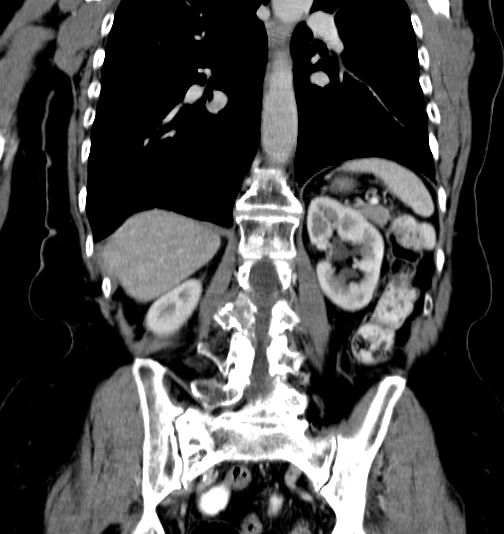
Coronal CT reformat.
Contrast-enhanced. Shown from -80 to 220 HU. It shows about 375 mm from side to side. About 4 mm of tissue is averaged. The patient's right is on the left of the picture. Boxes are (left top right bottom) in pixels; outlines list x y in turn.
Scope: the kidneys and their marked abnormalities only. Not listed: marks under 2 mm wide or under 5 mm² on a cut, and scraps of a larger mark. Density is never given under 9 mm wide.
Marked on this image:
Right kidney tissue: outline (188 279 197 279 201 283 201 291 198 296 193 312 190 316 180 323 172 331 166 331 162 333 151 328 146 315 152 304 167 292 179 287). Left kidney tissue: outline (317 198 330 198 337 203 362 214 365 219 377 229 383 240 384 254 380 267 380 276 377 284 376 294 370 299 366 306 360 309 348 310 338 306 321 288 321 284 317 274 317 266 322 260 327 260 334 269 334 273 337 276 344 278 346 282 349 284 356 284 359 282 364 275 364 272 362 270 363 267 358 254 357 247 352 240 339 235 335 231 329 231 324 240 314 245 309 239 307 231 307 214 311 203).
No focal lesion is recorded in either kidney on this cut.